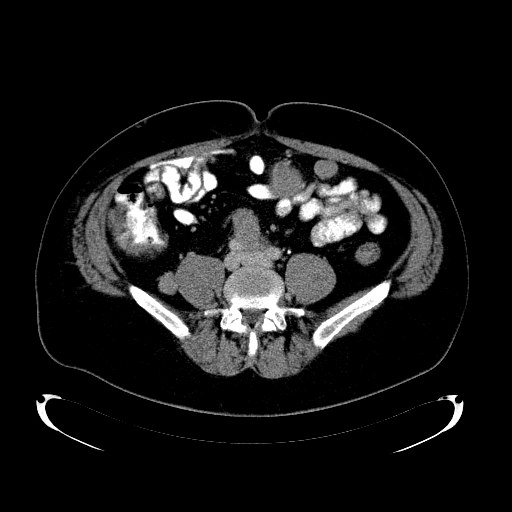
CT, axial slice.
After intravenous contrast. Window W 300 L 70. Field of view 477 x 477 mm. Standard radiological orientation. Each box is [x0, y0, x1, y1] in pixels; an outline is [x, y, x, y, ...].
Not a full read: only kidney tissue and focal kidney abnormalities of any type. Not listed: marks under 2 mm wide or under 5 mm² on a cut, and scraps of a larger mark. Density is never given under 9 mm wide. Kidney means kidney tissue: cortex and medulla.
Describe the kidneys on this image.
This slice is roughly 6 cm below the level of the kidneys and shows no kidney.